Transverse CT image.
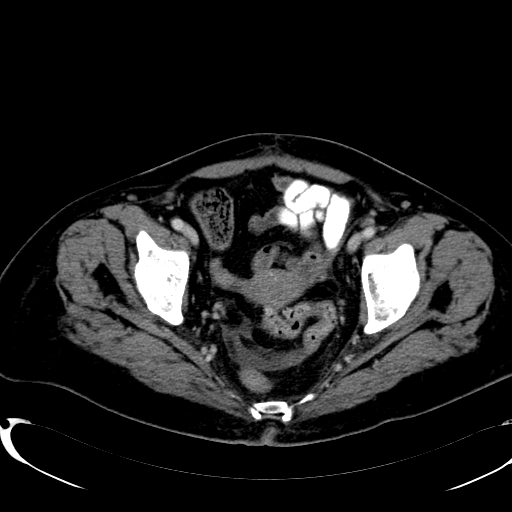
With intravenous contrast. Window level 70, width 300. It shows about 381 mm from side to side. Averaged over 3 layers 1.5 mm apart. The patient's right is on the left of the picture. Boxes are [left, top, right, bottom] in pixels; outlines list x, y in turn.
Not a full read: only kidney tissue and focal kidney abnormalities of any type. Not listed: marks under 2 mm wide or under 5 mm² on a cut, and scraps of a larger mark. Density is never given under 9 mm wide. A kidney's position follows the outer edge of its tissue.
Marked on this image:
No kidney is on this slice, which lies roughly 12 cm below the level of the kidneys.